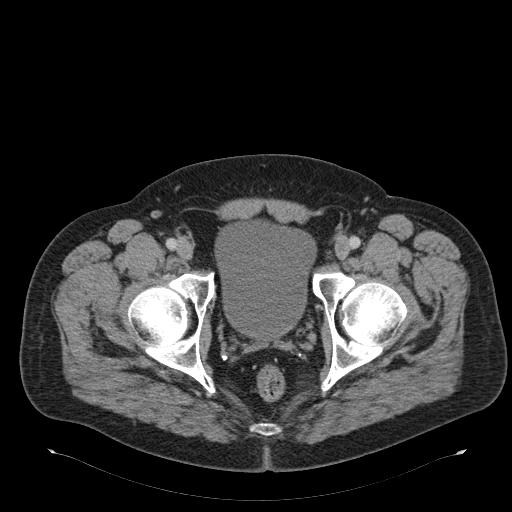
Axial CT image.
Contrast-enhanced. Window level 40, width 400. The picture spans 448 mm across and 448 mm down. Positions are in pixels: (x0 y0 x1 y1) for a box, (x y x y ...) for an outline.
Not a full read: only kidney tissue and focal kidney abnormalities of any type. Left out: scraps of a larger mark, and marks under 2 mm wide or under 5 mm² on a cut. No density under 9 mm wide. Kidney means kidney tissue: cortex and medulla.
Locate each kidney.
The slice lies below the level of the kidneys, by about 21 cm; no kidney tissue is cut.
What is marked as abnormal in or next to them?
None.